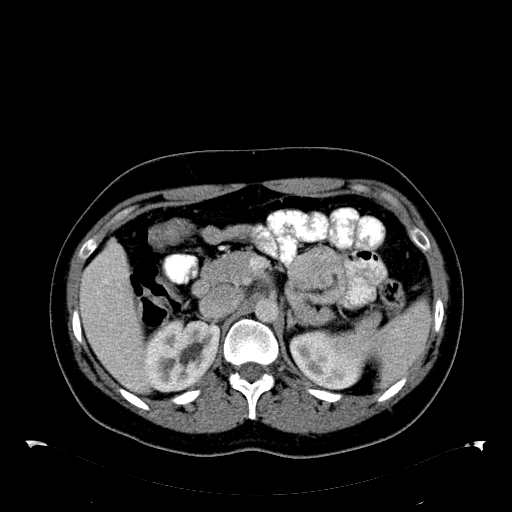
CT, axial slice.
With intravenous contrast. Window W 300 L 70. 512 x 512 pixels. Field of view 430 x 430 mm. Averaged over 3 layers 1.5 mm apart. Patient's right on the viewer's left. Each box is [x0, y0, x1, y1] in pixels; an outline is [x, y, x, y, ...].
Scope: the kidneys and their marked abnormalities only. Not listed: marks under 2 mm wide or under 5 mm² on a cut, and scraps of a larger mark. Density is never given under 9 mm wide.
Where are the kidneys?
Right kidney tissue: outline [176, 320, 181, 321, 184, 326, 186, 326, 193, 321, 201, 321, 209, 326, 216, 325, 220, 328, 219, 346, 214, 361, 199, 381, 195, 382, 193, 385, 181, 391, 159, 392, 151, 385, 148, 376, 145, 373, 145, 349, 152, 336, 164, 324]. Left kidney tissue: outline [317, 331, 325, 332, 332, 337, 330, 343, 334, 348, 343, 353, 348, 354, 353, 357, 357, 362, 361, 363, 362, 371, 354, 385, 341, 390, 333, 390, 319, 386, 310, 379, 308, 379, 302, 373, 298, 365, 295, 363, 291, 352, 291, 342, 293, 339, 295, 337, 305, 335, 306, 333], at the level of its upper third.
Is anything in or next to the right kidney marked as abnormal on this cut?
No. The right kidney shows no marked focal abnormality here.
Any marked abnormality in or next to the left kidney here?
No. The left kidney shows no marked focal abnormality here.